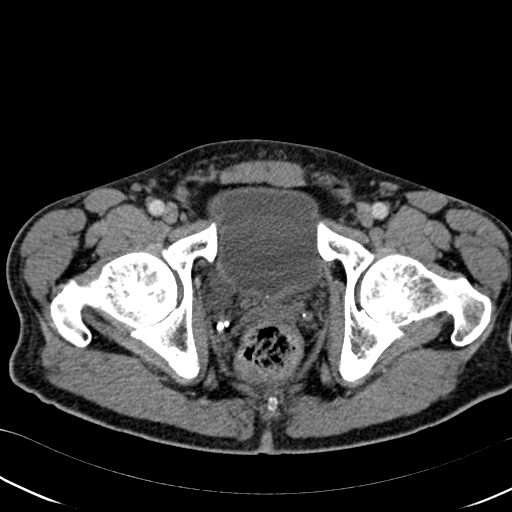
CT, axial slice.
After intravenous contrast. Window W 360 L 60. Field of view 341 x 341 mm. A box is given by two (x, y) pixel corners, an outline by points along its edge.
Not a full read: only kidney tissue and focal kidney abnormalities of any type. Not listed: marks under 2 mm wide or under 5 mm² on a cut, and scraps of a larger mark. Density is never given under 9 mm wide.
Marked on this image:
No kidney is on this slice, which lies about 19 cm below the level of the kidneys.